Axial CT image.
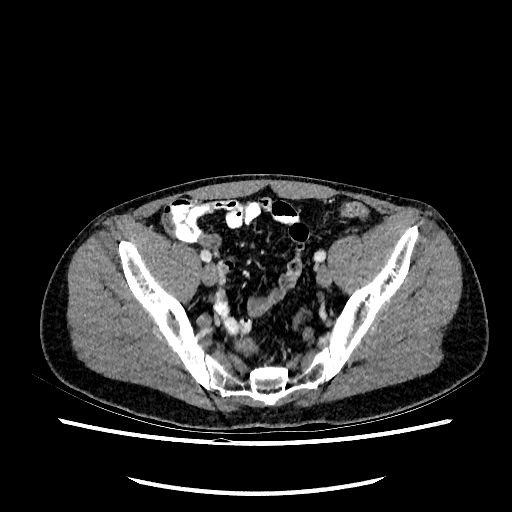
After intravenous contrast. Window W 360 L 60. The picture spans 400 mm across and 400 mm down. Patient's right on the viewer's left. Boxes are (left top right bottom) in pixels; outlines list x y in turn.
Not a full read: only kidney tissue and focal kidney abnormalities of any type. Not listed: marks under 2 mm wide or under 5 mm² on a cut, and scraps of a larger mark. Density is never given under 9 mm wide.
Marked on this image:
The slice lies below the level of the kidneys, by about 12 cm; no kidney tissue is cut.